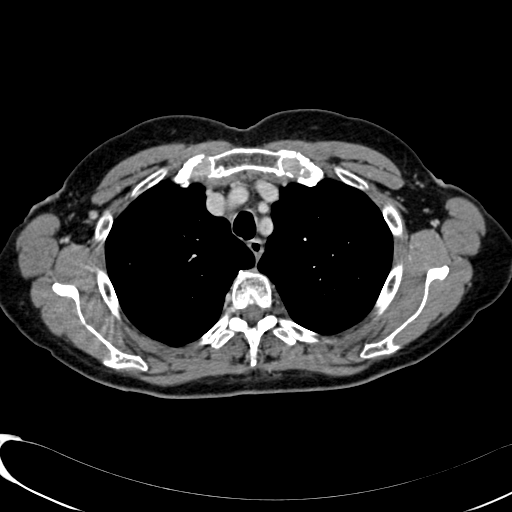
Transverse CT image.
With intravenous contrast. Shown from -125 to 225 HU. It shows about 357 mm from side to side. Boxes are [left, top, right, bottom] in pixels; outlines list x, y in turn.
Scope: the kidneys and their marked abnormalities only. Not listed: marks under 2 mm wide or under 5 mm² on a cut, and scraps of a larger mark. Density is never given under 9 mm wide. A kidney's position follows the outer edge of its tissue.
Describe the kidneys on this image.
The slice lies above the level of the kidneys, by roughly 21 cm; no kidney tissue is cut.